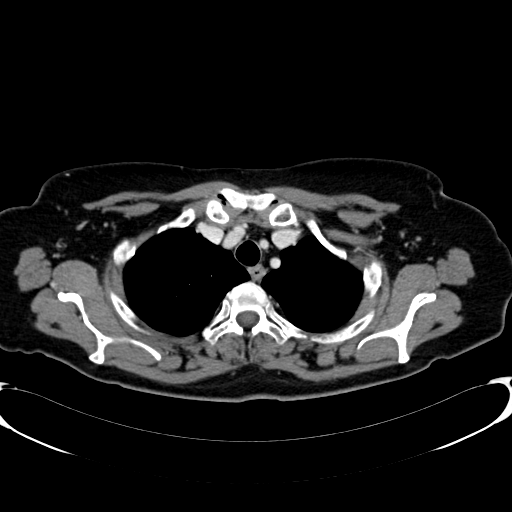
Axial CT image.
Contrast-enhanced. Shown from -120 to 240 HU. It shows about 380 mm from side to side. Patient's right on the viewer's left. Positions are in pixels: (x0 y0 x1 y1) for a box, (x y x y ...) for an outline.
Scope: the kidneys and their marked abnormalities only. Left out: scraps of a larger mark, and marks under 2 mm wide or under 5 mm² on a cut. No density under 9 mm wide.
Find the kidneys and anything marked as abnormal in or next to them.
This slice is roughly 24 cm above the level of the kidney and shows no kidney.